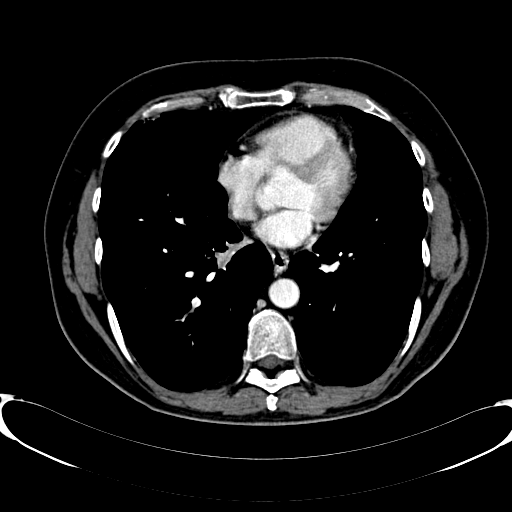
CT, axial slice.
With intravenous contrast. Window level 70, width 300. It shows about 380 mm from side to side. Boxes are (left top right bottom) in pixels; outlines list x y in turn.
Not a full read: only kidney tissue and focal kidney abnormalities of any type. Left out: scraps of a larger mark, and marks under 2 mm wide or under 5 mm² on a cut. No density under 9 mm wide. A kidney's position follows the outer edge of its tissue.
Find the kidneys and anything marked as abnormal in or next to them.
This slice is roughly 13 cm above the level of the kidneys and shows no kidney.